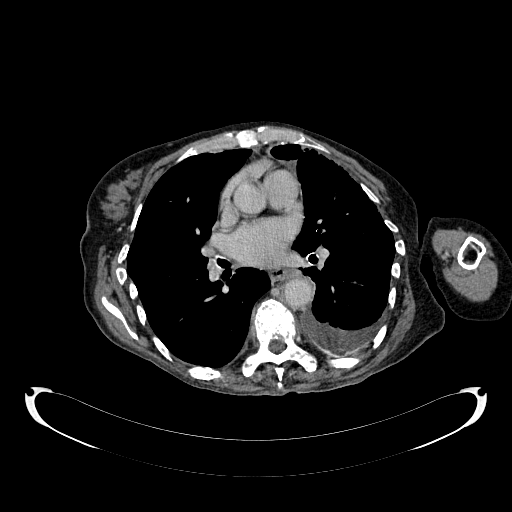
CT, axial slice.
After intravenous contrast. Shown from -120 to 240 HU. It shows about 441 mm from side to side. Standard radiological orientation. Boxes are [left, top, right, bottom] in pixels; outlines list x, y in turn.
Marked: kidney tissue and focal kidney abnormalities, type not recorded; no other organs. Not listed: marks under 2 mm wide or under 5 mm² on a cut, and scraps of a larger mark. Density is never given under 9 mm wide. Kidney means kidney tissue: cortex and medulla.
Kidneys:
This slice is about 10 cm above the level of the kidneys and shows no kidney.